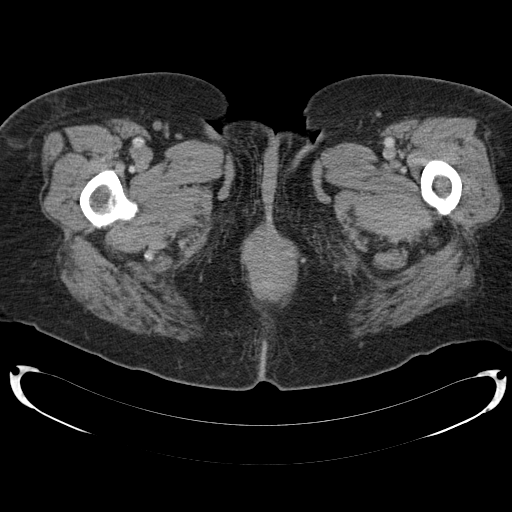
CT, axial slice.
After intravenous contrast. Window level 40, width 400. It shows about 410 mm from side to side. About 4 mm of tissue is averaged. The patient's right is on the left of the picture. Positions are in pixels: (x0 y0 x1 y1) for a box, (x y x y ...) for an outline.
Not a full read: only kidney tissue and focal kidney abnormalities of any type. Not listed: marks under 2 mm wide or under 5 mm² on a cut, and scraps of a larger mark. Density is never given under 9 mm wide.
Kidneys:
No kidney is on this slice, which lies about 23 cm below the level of the kidney.